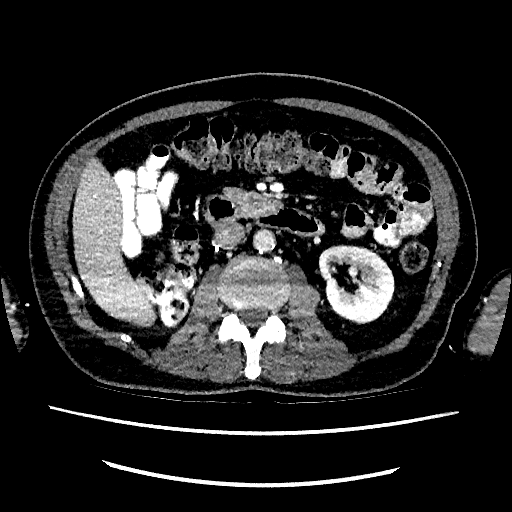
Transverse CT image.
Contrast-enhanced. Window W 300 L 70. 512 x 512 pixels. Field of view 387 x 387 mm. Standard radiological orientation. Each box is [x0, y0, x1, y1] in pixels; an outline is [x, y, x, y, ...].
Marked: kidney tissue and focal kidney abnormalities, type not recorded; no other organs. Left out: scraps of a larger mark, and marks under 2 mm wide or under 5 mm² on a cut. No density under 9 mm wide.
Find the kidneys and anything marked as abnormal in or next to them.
There is no right kidney. Left kidney tissue: [317, 244, 395, 325].
The left kidney shows no marked lesion here.